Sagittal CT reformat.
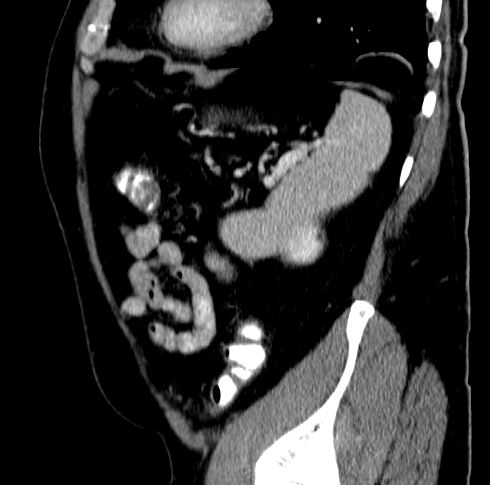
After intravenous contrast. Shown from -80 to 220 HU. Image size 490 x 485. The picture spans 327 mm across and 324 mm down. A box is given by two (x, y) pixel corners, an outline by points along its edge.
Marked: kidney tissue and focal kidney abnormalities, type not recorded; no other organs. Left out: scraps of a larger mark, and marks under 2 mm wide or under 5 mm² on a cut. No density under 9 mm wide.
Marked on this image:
Left kidney tissue: outline (305, 229) (319, 230) (317, 234) (317, 239) (320, 241) (322, 240) (323, 241) (322, 249) (317, 257) (311, 263) (291, 263) (285, 257) (285, 253) (287, 251) (285, 249) (286, 241) (293, 238).
Focal lesion of the left kidney, at (317, 233)-(322, 241); only its edge is cut here.